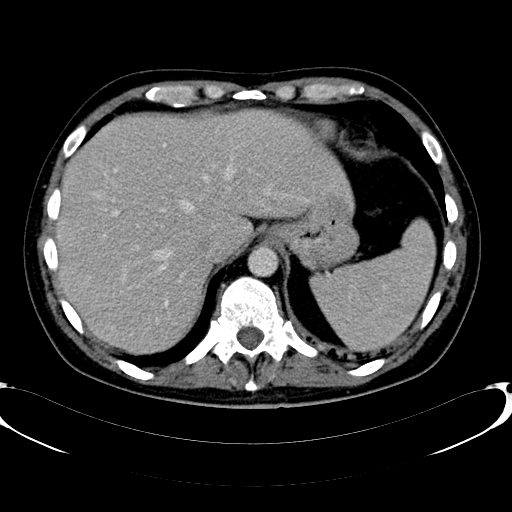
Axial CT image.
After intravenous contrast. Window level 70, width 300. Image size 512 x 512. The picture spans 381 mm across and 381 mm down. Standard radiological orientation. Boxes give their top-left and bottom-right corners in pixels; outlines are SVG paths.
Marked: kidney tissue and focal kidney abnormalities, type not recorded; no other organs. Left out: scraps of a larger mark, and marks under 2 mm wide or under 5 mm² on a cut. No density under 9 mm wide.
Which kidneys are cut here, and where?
This slice is less than 3 cm above the level of the kidneys and shows no kidney.
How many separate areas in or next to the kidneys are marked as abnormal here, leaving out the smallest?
None.